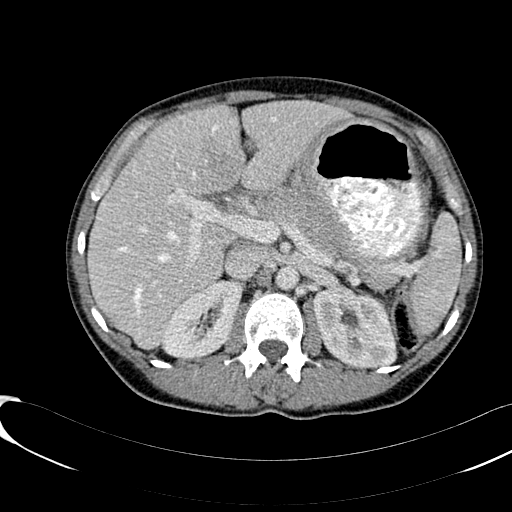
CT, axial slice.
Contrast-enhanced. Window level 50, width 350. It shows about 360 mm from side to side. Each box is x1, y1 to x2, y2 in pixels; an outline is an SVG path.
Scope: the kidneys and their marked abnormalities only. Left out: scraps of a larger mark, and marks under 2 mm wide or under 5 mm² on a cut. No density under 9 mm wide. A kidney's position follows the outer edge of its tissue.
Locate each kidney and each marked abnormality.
Right kidney tissue: x1=163 y1=280 x2=244 y2=360. Left kidney x1=313 y1=288 x2=398 y2=369.
No focal abnormality is marked in either kidney on this image.